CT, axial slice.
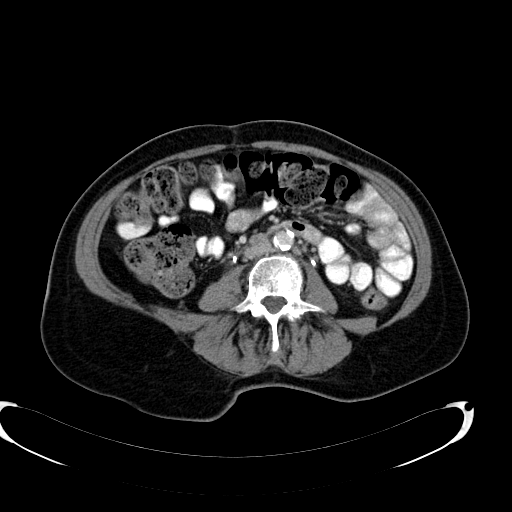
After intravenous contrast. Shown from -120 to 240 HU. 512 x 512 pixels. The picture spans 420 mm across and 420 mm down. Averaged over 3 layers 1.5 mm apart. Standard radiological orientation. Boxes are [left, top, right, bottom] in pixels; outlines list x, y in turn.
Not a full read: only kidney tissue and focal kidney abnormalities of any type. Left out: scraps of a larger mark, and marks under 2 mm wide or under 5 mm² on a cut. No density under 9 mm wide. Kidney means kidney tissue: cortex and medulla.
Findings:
The slice lies below the level of the kidneys, by less than 3 cm; no kidney tissue is cut.